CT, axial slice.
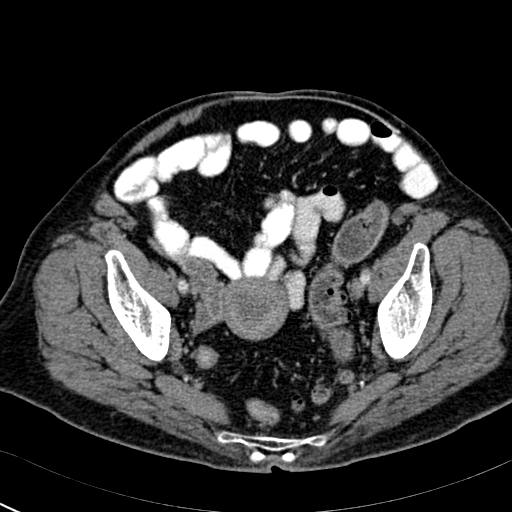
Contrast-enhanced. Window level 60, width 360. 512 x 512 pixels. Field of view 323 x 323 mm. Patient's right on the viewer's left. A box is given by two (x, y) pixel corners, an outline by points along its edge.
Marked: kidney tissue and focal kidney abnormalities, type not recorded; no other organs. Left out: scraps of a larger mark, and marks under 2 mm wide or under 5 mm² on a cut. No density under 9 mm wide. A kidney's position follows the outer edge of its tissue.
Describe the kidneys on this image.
No kidney is on this slice, which lies roughly 12 cm below the level of the kidneys.